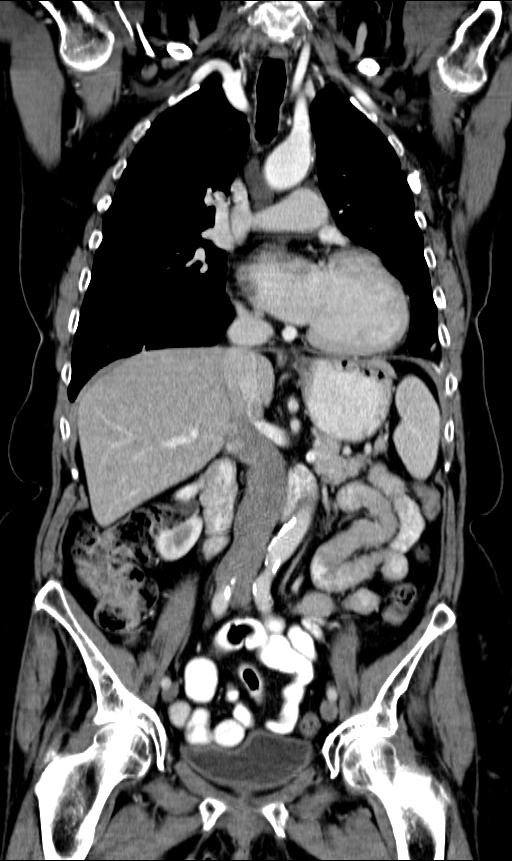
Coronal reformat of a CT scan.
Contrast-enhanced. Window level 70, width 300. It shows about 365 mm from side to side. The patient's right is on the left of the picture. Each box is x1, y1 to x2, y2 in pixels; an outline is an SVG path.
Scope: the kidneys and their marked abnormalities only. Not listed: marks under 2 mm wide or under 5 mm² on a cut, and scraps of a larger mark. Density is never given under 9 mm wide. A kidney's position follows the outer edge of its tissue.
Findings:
Right kidney x1=155 y1=512 x2=204 y2=563. No left kidney on this image.